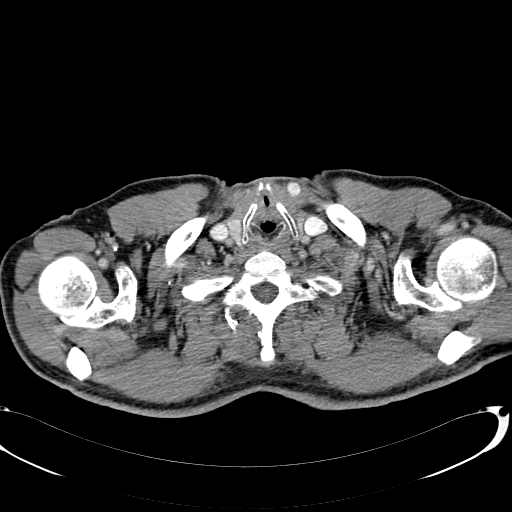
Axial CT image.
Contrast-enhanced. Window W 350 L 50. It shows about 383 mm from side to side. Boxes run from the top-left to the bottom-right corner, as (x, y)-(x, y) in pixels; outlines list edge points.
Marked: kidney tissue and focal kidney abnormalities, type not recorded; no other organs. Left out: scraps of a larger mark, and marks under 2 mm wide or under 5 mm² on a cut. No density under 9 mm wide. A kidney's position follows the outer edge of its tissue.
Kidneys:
The slice lies above the level of the kidneys, by roughly 31 cm; no kidney tissue is cut.